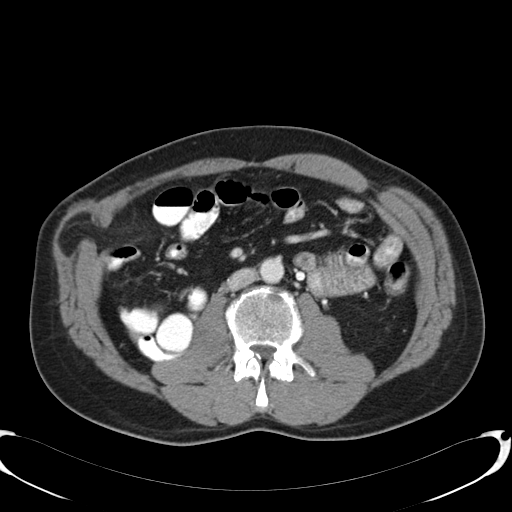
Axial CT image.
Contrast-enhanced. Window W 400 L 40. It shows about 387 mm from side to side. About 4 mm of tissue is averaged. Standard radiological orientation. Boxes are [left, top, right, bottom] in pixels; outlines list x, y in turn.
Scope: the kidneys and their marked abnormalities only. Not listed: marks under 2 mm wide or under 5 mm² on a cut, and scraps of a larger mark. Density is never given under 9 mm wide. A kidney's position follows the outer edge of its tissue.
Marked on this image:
No kidney is on this slice, which lies less than 3 cm below the level of the kidney.